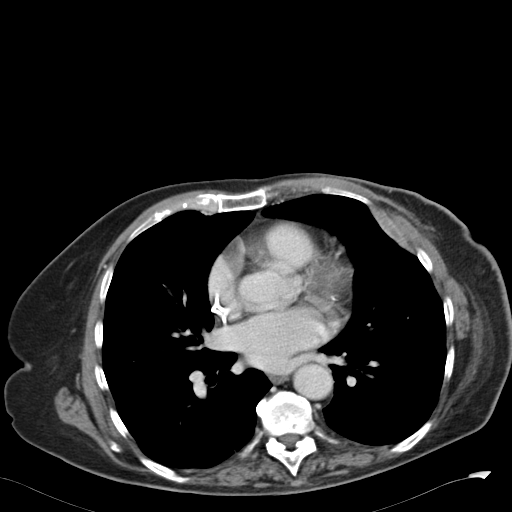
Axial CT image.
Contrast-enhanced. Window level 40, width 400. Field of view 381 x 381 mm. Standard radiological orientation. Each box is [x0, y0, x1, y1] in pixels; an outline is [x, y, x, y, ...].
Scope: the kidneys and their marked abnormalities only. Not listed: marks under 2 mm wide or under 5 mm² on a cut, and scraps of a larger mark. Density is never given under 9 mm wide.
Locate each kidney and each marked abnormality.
No kidney is on this slice, which lies about 8 cm above the level of the kidneys.